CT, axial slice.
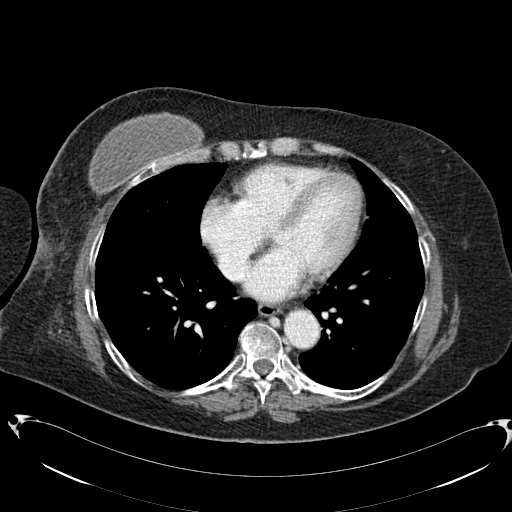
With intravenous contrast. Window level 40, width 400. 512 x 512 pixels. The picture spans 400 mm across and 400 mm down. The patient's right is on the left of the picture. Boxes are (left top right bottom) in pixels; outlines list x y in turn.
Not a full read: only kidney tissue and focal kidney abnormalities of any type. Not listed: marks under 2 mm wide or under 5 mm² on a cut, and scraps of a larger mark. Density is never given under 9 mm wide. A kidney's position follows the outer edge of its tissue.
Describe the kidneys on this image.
The slice lies above the level of the kidneys, by roughly 10 cm; no kidney tissue is cut.